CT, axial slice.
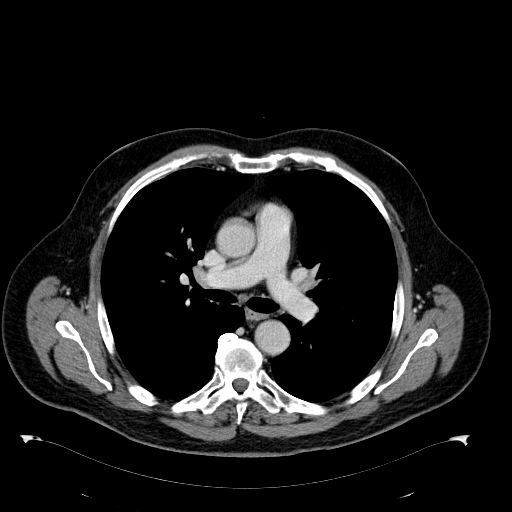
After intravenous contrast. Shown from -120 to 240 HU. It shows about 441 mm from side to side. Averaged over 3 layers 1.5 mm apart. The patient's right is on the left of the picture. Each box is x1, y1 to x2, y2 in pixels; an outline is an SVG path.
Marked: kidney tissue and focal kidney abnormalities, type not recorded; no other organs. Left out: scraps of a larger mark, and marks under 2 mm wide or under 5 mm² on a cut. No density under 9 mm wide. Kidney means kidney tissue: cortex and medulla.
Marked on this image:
The slice lies above the level of the kidneys, by roughly 13 cm; no kidney tissue is cut.